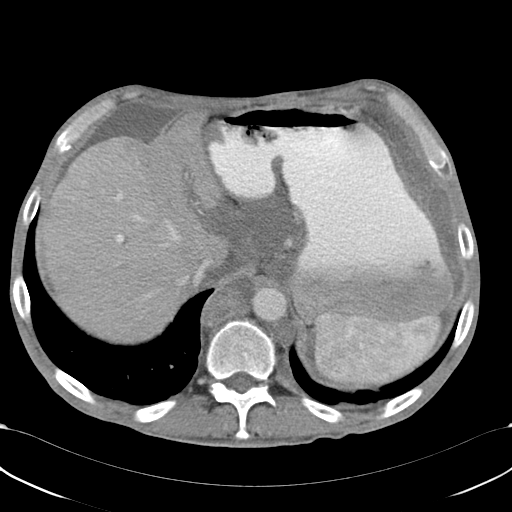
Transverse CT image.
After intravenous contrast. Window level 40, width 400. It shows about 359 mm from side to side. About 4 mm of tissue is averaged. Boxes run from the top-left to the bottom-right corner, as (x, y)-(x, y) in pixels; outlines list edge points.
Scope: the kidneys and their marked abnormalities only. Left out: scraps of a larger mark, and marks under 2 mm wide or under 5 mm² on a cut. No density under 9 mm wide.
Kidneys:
The slice lies above the level of the kidney, by roughly 5 cm; no kidney tissue is cut.